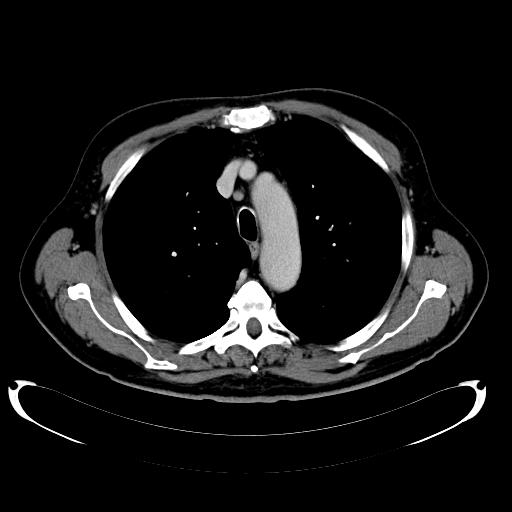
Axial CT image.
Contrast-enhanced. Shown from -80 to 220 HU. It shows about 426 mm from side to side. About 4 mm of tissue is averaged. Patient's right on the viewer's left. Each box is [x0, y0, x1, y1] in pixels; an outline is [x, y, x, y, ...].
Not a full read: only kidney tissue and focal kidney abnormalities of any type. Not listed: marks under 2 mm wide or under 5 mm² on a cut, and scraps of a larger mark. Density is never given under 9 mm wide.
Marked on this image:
This slice is roughly 20 cm above the level of the kidneys and shows no kidney.